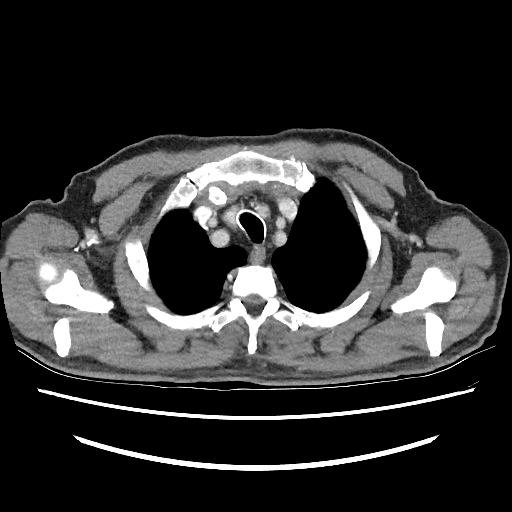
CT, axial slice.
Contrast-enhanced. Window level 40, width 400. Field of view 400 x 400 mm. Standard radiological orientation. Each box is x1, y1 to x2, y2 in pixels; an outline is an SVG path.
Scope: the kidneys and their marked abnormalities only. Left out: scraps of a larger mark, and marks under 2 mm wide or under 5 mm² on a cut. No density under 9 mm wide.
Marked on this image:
This slice is roughly 21 cm above the level of the kidneys and shows no kidney.